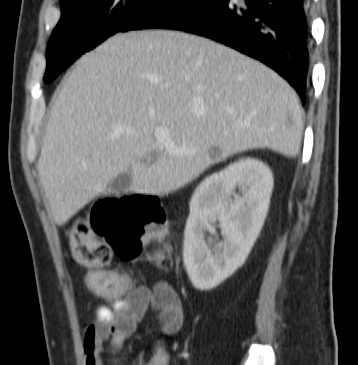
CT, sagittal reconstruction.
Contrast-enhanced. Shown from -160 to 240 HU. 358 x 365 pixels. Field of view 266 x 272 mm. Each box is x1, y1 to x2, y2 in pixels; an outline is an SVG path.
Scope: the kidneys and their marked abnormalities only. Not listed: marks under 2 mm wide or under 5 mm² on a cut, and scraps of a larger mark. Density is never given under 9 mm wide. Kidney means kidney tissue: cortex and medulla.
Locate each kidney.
The right renal parenchyma is at x1=182 y1=155 x2=276 y2=292.
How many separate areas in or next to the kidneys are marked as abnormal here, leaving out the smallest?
None.
No focal lesion is recorded in the right kidney on this cut.